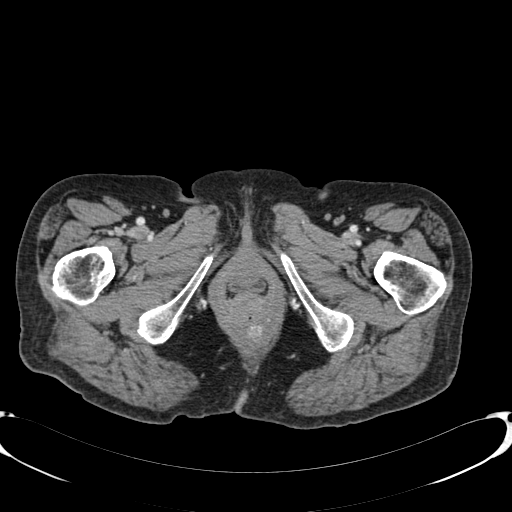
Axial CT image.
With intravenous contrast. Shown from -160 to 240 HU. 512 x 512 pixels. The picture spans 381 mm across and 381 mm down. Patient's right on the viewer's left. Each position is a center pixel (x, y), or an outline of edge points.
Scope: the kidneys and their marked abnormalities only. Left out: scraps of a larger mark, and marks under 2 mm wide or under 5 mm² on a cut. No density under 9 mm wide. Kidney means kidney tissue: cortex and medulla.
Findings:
This slice is roughly 18 cm below the level of the kidney and shows no kidney.